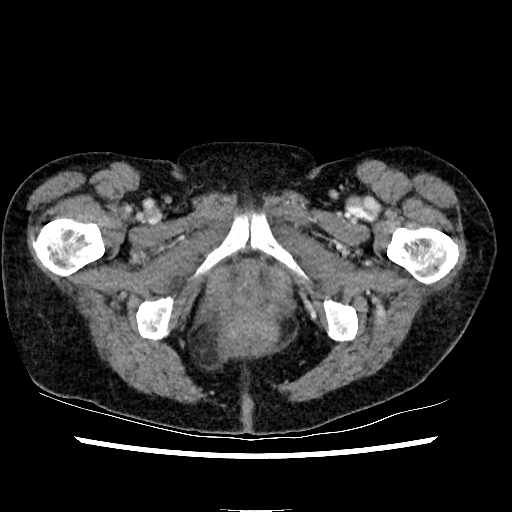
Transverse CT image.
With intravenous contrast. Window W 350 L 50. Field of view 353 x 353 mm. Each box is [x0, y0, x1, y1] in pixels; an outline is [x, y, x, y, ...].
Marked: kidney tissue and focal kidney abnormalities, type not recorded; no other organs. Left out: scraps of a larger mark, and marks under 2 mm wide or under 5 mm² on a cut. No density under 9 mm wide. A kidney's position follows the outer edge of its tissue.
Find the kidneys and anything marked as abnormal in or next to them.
This slice is roughly 19 cm below the level of the kidneys and shows no kidney.